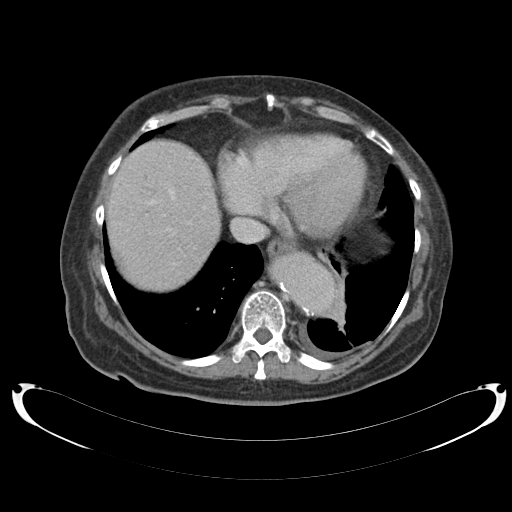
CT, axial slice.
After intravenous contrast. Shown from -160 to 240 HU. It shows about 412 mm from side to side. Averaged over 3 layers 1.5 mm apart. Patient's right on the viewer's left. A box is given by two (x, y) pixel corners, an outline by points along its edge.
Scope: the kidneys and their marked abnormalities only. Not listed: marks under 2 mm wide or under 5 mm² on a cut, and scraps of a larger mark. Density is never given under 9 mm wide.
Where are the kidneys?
No kidney is on this slice, which lies about 6 cm above the level of the kidneys.
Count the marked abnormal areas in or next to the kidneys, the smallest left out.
None.